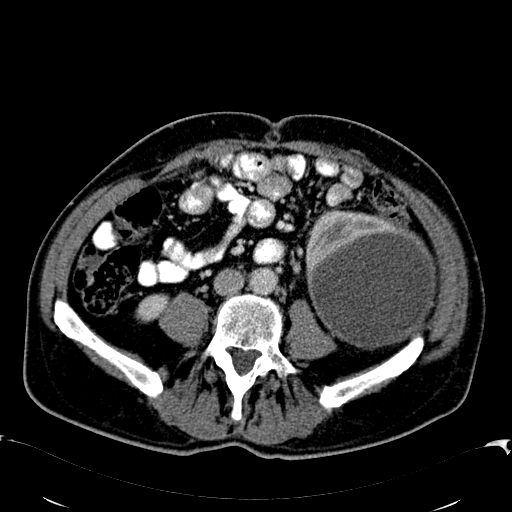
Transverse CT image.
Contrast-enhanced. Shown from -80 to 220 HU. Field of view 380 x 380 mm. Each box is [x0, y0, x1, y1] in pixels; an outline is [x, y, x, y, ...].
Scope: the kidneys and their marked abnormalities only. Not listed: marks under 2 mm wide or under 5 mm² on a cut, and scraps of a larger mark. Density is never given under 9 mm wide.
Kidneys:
The right renal parenchyma is at [135, 293, 170, 321]; the slice crosses its lower pole. Left kidney tissue: outline [330, 212, 353, 213, 372, 219, 380, 220, 395, 228, 360, 235, 347, 240, 321, 258, 314, 265, 309, 274, 308, 245, 310, 234, 313, 228, 322, 217].
97 mm abnormality of the left kidney, outline [388, 229, 411, 231, 421, 238, 424, 245, 430, 252, 436, 270, 436, 288, 433, 307, 425, 319, 424, 323, 417, 331, 404, 340, 383, 347, 355, 346, 336, 338, 326, 327, 311, 300, 308, 290, 309, 274, 314, 264, 320, 258, 346, 240, 359, 235, 384, 231]; about 20 HU inside, near water density, hypodense to the adjacent parenchyma (90 HU).
The right kidney shows no marked abnormality here.